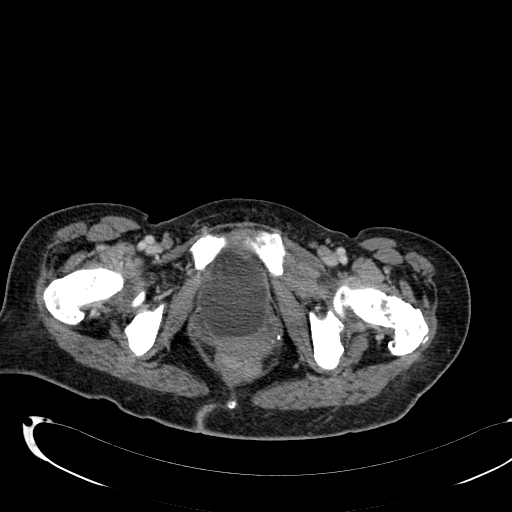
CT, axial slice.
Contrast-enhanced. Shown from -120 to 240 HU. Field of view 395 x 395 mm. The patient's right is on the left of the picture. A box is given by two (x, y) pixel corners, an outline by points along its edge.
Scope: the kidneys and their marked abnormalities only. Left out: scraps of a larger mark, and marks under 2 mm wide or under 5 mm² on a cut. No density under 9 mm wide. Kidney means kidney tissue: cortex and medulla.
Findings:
The slice lies below the level of the kidneys, by roughly 16 cm; no kidney tissue is cut.